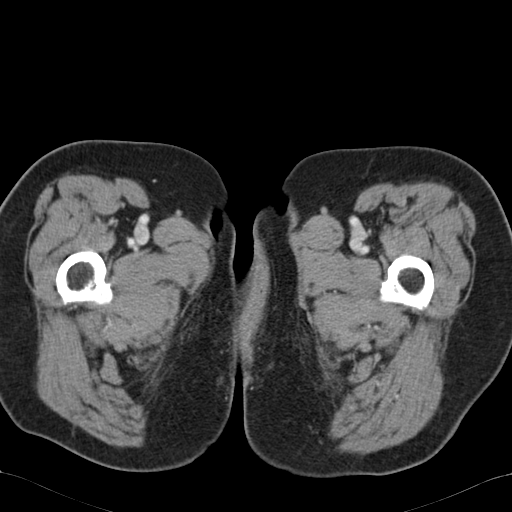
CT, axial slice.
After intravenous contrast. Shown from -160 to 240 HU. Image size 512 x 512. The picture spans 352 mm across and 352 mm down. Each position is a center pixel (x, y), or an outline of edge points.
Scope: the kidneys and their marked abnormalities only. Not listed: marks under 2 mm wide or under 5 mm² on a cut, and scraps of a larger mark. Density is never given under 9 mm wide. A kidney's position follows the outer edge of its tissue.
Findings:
This slice is about 24 cm below the level of the kidney and shows no kidney.